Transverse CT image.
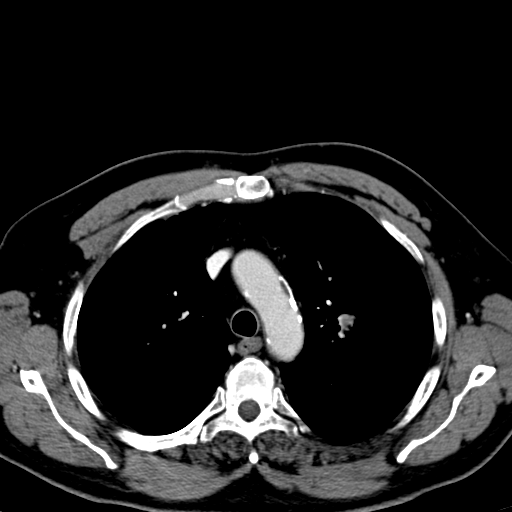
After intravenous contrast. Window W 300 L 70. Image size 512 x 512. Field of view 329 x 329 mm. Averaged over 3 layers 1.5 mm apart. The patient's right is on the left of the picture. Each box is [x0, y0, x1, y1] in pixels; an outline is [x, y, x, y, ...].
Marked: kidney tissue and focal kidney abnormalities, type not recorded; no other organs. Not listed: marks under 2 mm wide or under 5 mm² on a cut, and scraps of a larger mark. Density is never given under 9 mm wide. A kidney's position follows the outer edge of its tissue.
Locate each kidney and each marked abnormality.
No kidney is on this slice, which lies roughly 16 cm above the level of the kidneys.